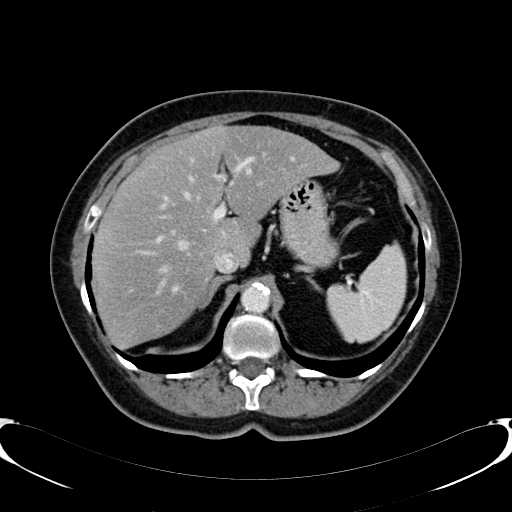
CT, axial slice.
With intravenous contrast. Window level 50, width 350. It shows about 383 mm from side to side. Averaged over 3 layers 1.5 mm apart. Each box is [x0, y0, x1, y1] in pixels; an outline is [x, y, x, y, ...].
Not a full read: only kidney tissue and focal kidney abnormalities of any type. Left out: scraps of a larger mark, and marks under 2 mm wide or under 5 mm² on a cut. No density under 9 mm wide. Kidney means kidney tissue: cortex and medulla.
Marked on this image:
No kidney is on this slice, which lies less than 3 cm above the level of the kidneys.